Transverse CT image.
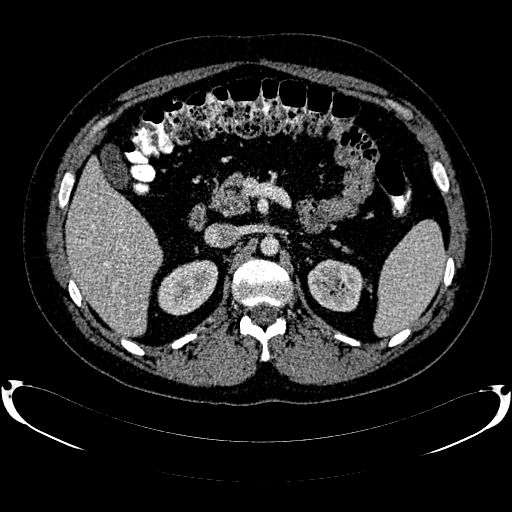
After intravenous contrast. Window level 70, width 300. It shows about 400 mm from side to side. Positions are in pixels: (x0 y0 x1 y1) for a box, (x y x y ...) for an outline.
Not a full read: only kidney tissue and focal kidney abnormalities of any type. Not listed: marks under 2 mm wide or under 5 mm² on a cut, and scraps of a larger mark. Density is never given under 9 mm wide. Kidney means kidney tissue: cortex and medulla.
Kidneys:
Right kidney (155 258 220 317), at the level of its upper pole. Left kidney (306 258 366 314); the slice crosses its upper pole.
No focal abnormality is marked in either kidney on this image.